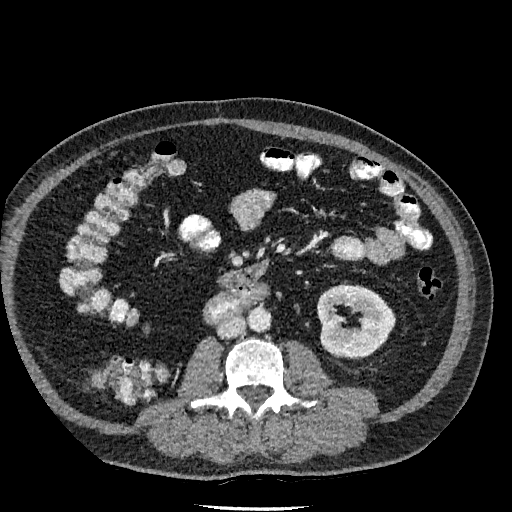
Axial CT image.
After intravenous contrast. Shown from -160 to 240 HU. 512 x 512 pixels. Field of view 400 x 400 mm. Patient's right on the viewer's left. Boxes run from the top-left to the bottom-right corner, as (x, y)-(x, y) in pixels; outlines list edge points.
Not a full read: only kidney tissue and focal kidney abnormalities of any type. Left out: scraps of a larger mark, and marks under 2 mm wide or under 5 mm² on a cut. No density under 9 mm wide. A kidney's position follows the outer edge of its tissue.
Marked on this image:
There is no right kidney. The left renal parenchyma is at (316, 284)-(396, 358).
No focal abnormality is marked in the left kidney on this image.